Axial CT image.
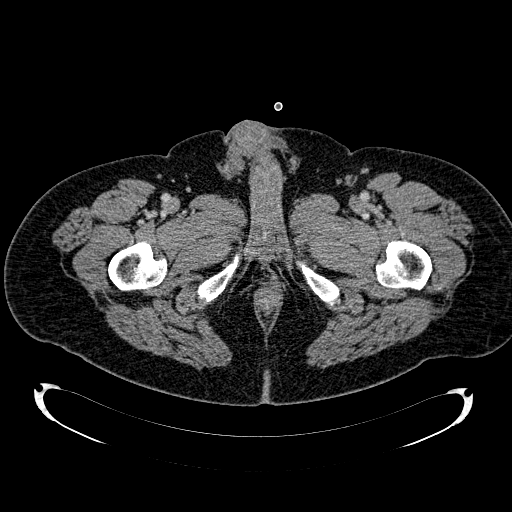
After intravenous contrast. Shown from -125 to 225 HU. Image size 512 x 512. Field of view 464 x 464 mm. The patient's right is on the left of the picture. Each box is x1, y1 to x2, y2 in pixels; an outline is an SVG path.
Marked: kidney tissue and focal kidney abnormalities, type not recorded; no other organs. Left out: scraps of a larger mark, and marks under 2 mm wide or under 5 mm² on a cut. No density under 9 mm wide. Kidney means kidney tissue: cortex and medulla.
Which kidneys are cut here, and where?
The slice lies below the level of the kidneys, by about 25 cm; no kidney tissue is cut.
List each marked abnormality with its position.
None.